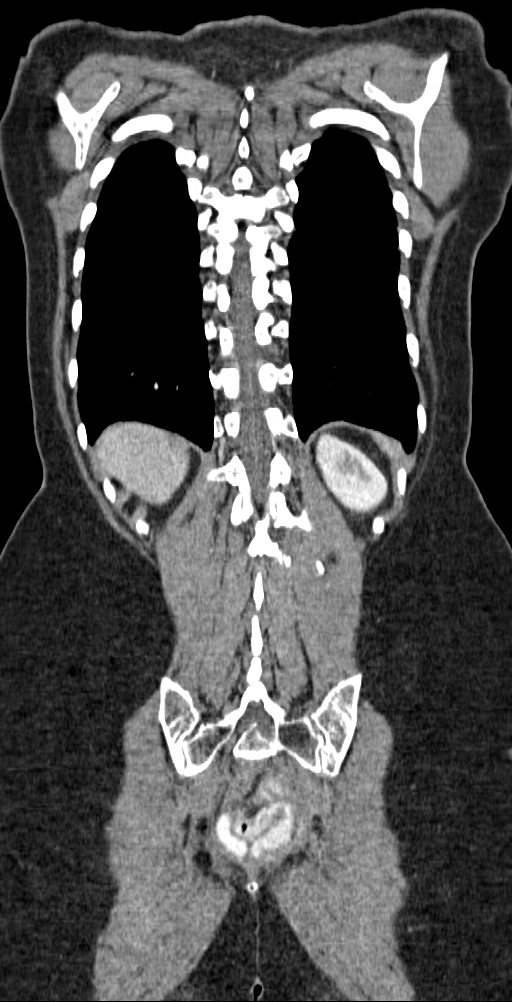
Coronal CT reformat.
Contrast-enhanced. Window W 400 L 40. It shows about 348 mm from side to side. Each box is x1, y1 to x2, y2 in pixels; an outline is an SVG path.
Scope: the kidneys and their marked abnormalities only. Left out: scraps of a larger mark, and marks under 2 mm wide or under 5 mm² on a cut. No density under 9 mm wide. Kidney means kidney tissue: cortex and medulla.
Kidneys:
No right kidney on this image. Left kidney tissue: outline M321 435H334L341 441L354 446L372 461L384 477L386 481V490L384 493L383 500L371 508L369 512H354L350 508L342 505L341 502L330 492L326 480L320 470V451L318 445Z.
No focal abnormality is marked in the left kidney on this image.